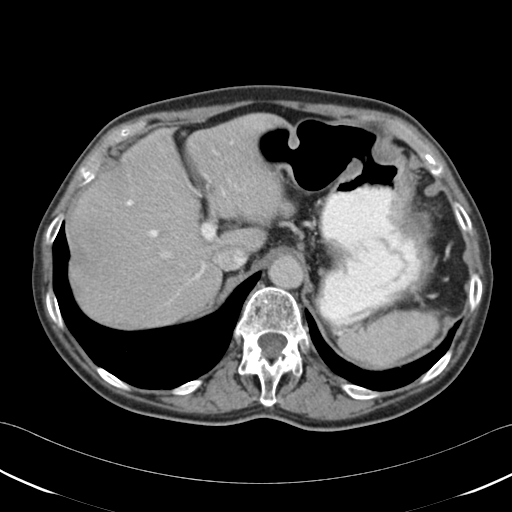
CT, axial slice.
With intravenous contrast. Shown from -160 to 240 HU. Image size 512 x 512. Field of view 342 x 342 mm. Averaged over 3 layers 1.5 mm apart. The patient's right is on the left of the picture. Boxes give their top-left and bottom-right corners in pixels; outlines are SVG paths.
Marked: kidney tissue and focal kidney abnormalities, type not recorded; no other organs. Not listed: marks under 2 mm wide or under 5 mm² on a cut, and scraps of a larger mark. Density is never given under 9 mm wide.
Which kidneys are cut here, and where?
No kidney is on this slice, which lies less than 3 cm above the level of the kidneys.
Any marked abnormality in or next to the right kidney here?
No.
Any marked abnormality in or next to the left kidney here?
No.